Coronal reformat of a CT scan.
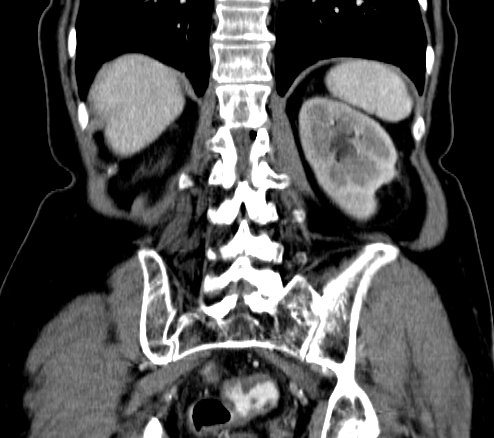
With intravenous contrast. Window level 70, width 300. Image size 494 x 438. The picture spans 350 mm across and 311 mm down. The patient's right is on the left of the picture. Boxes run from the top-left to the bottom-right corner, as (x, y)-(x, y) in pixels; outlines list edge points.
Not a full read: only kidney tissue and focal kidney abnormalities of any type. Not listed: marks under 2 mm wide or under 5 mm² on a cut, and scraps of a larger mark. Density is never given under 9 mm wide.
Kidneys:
No right kidney on this image. Left kidney (297, 95)-(399, 222).
No focal abnormality is marked in the left kidney on this image.